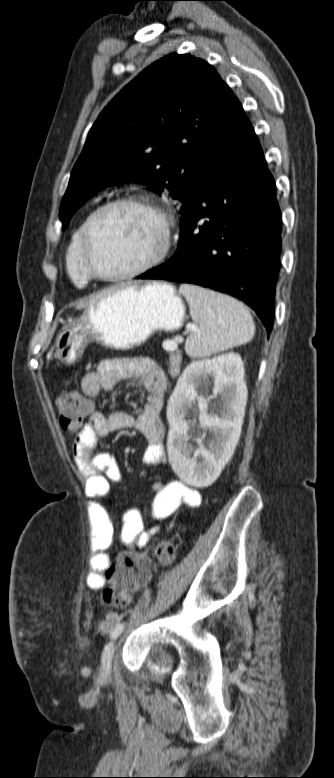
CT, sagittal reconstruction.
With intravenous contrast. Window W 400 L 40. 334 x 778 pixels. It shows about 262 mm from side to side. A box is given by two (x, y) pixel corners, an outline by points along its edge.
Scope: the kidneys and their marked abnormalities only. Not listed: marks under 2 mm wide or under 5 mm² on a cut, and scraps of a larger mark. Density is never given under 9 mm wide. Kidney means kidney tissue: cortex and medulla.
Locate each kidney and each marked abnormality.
Left kidney tissue: outline (231, 353) (238, 354) (240, 356) (242, 361) (244, 362) (245, 368) (247, 400) (240, 439) (232, 455) (231, 460) (224, 467) (218, 479) (207, 488) (196, 488) (184, 479) (182, 479) (172, 469) (170, 459) (167, 454) (167, 437) (168, 431) (170, 429) (170, 425) (167, 419) (168, 401) (176, 388) (177, 382) (184, 372) (186, 366) (191, 362) (195, 362) (201, 358) (215, 358) (222, 354).
No focal abnormality is marked in the left kidney on this image.